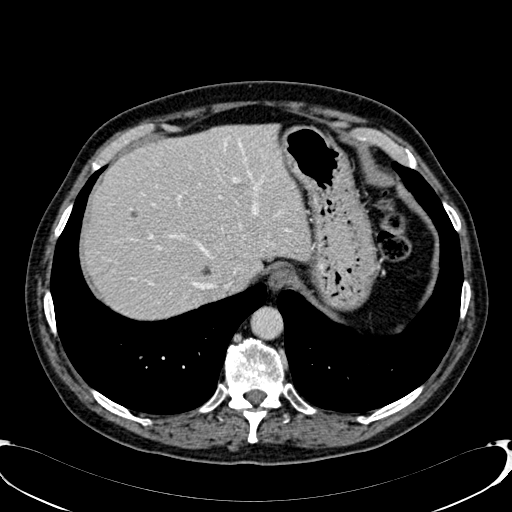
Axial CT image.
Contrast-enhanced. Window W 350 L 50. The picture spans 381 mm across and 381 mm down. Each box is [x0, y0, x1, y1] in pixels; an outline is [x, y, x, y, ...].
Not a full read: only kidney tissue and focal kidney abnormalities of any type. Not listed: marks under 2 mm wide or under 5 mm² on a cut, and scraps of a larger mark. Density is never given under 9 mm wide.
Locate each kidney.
The slice lies above the level of the kidneys, by roughly 6 cm; no kidney tissue is cut.
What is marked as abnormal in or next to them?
None.